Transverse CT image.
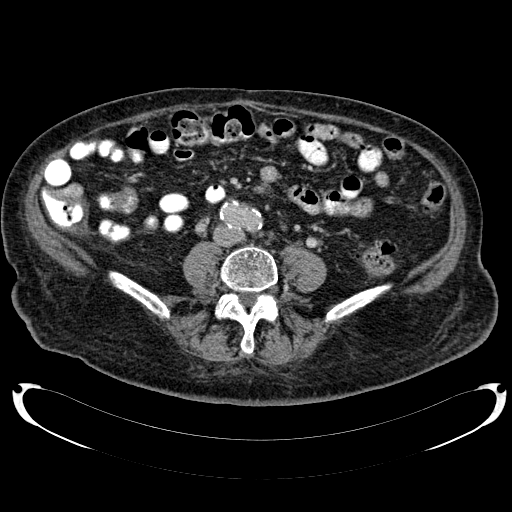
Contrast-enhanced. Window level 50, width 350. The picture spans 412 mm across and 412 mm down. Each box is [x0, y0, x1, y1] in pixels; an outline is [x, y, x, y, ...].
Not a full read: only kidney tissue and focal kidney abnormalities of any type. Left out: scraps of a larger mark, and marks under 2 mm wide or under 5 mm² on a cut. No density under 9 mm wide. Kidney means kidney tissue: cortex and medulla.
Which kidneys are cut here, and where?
This slice is less than 3 cm below the level of the kidneys and shows no kidney.
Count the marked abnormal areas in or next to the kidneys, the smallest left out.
None.